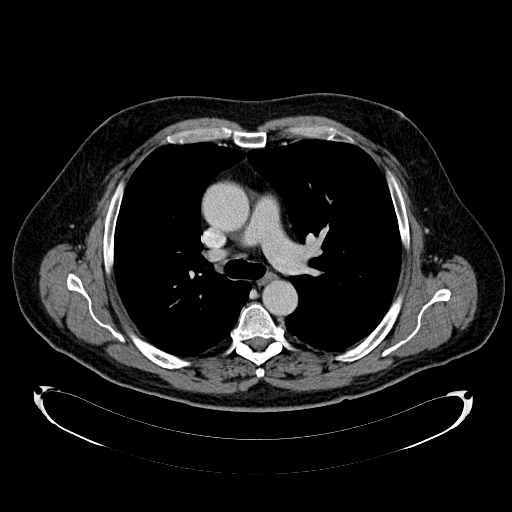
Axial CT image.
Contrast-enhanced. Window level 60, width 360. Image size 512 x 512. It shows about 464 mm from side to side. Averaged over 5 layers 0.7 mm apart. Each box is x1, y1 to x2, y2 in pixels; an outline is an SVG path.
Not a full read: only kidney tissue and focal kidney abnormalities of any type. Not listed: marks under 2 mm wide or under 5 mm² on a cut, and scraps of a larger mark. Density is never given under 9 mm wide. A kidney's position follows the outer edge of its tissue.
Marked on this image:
This slice is about 18 cm above the level of the kidneys and shows no kidney.